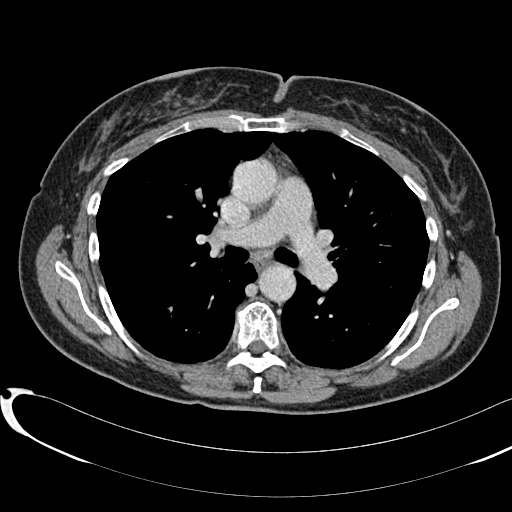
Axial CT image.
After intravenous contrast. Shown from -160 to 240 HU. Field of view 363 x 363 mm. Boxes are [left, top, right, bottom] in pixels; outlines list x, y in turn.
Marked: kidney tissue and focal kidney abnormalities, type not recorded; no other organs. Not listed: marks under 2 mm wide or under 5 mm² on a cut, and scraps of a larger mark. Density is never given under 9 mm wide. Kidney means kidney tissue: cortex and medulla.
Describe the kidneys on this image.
No kidney is on this slice, which lies about 15 cm above the level of the kidneys.